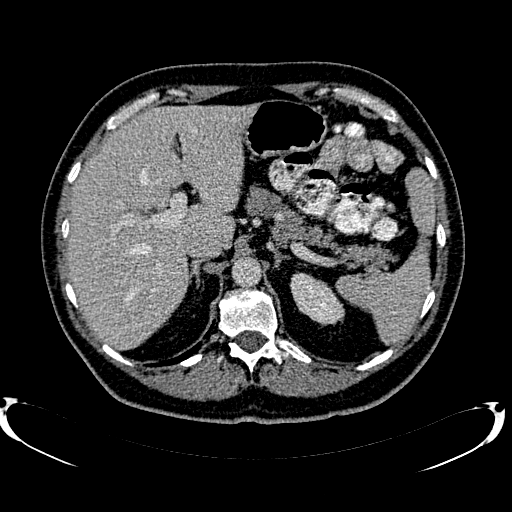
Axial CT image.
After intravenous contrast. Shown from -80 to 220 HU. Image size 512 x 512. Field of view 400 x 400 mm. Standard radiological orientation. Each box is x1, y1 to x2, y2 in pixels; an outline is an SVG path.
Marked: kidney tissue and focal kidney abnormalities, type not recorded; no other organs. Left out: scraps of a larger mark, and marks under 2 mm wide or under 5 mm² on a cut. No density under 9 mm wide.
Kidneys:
This cut lies at the very end of the right kidney. Left kidney tissue: outline M298 274L312 277L329 287L335 298L343 308V314L333 324L326 325L317 323L298 308L292 292V279L295 275Z, at the level of its upper pole.
The left kidney shows no marked lesion here.